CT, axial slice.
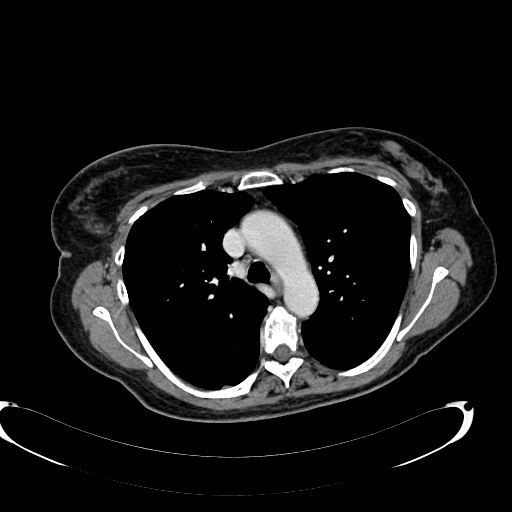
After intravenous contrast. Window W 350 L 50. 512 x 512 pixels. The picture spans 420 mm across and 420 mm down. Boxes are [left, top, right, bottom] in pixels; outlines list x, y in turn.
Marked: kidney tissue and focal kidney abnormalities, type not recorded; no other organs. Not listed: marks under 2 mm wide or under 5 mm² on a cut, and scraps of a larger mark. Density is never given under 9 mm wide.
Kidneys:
This slice is about 17 cm above the level of the kidneys and shows no kidney.